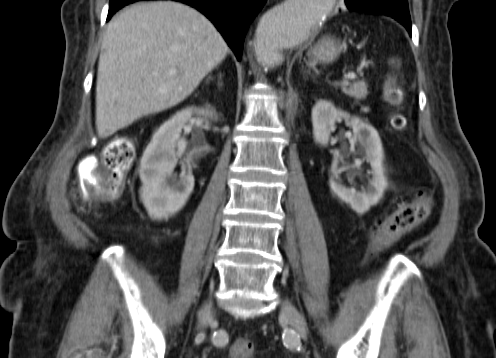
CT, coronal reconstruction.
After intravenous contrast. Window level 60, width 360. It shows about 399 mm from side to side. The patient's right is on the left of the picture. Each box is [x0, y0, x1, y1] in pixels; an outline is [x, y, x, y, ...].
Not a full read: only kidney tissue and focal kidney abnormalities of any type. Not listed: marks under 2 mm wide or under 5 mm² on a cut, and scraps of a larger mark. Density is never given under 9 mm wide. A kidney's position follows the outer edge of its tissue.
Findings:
Right kidney [137, 105, 213, 223]. Left kidney [310, 98, 389, 218].
[{"finding": "focal lesion", "kidney": "right", "site": "medial part", "size": "6 mm", "location": "[178, 183, 187, 193]"},
{"finding": "focal lesion", "kidney": "left", "notes": "seen only at its margin on this cut", "location": "[332, 178, 340, 184]"},
{"finding": "focal lesion", "kidney": "left", "site": "lateral part", "size": "9 mm", "location": "[359, 126, 372, 139]"},
{"finding": "focal lesion", "kidney": "left", "notes": "seen only at its margin on this cut", "location": "[364, 184, 370, 189]"}]